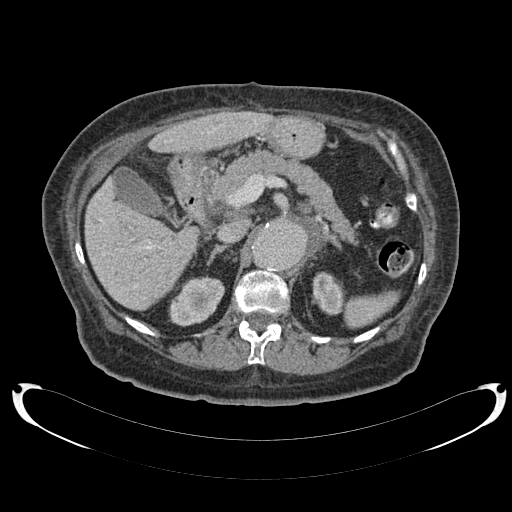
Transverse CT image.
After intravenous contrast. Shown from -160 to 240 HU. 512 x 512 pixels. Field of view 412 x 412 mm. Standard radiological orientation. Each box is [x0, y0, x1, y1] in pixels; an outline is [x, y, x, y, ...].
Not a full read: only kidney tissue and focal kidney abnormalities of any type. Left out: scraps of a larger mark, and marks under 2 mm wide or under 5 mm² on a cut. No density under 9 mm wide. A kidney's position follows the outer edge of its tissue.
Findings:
Right kidney [167, 275, 226, 328], at the level of its upper third. Left kidney tissue: [311, 270, 346, 316], cut through its upper third.
Focal lesion of the right kidney, lateral part, 6 x 4 mm, at [172, 296, 180, 304]. Focal lesion of the left kidney, anteromedial part, 8 x 5 mm, at [318, 276, 327, 289].